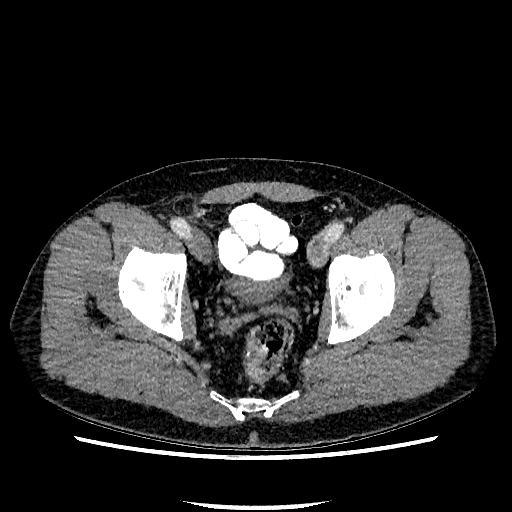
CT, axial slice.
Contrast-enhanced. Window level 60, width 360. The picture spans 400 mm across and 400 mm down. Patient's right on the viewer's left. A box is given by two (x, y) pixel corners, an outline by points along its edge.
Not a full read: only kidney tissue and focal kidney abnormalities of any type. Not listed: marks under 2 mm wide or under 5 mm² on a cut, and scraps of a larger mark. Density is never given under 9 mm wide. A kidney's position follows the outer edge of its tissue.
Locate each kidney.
No kidney is on this slice, which lies about 17 cm below the level of the kidneys.
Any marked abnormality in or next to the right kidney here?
No.
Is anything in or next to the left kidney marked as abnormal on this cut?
No.